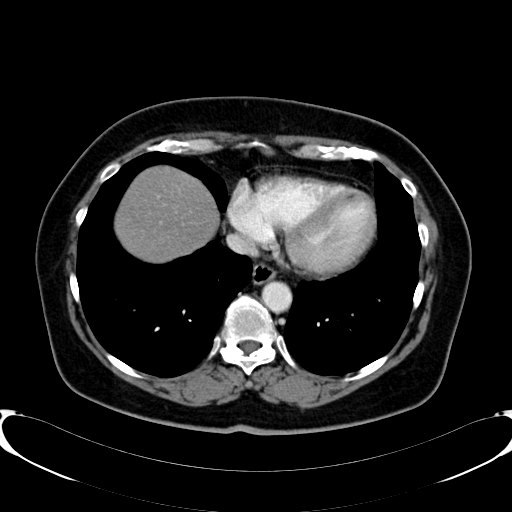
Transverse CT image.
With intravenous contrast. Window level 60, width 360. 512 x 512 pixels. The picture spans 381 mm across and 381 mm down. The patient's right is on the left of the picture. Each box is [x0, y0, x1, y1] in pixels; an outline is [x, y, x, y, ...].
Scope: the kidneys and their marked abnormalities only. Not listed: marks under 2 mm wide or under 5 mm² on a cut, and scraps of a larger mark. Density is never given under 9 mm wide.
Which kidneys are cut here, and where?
No kidney is on this slice, which lies roughly 7 cm above the level of the kidneys.
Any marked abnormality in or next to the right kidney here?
No.
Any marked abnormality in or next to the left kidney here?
No.